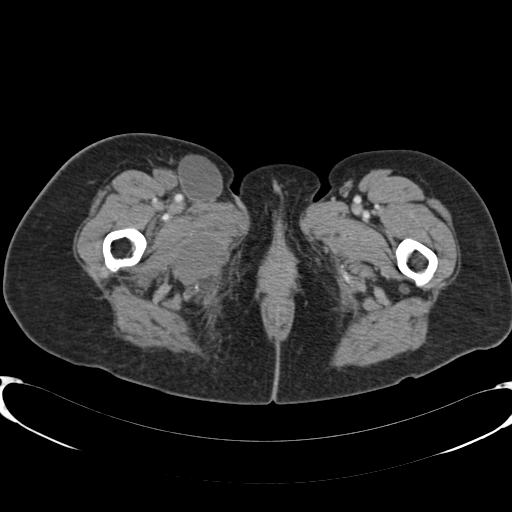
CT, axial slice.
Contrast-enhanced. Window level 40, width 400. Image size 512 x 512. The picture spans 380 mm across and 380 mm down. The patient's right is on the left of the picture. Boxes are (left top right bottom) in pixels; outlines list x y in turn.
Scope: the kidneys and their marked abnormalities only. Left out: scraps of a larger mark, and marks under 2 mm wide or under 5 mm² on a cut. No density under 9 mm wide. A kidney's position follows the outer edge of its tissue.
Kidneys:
This slice is about 22 cm below the level of the kidneys and shows no kidney.